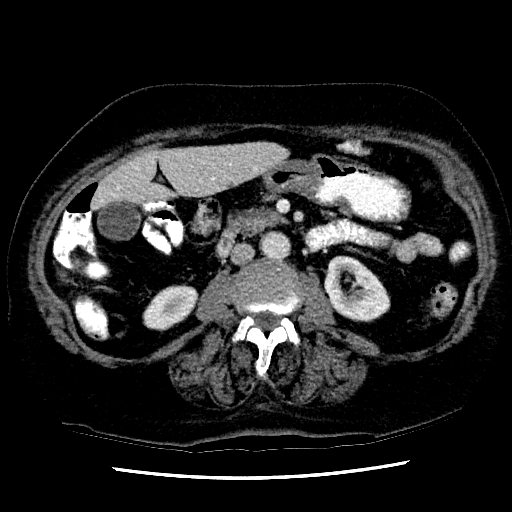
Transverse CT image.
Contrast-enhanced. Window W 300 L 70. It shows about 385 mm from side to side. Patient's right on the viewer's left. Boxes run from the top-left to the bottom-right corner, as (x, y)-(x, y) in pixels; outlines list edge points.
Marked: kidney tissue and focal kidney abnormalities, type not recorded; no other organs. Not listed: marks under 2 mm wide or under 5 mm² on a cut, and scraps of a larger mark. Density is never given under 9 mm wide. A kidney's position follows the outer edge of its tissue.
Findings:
Right kidney (141, 284)-(199, 332), at the level of its lower pole. Left kidney tissue: (323, 254)-(392, 323).
No abnormality is recorded in either kidney on this cut.